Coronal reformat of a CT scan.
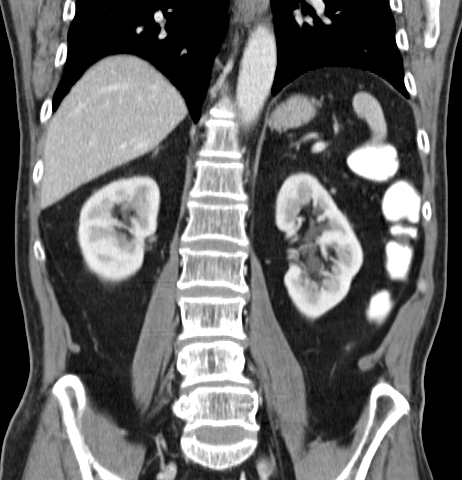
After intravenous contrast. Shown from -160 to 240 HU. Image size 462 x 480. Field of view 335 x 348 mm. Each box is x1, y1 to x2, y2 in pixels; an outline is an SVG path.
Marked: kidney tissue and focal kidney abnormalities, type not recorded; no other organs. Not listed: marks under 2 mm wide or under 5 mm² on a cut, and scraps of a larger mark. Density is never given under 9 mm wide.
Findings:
Right kidney tissue: x1=77 y1=174 x2=162 y2=283. The left renal parenchyma is at x1=274 y1=172 x2=365 y2=322.
No focal lesion is recorded in either kidney on this cut.